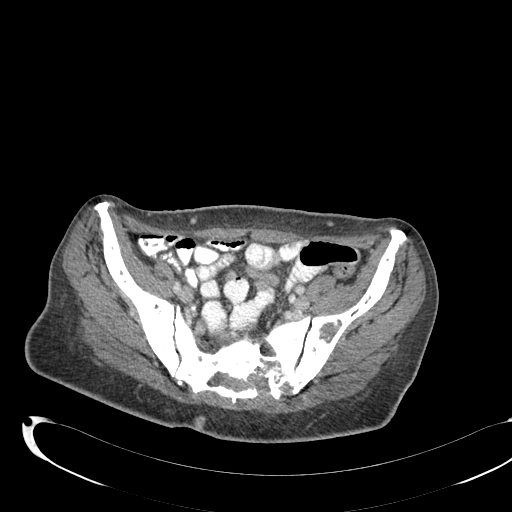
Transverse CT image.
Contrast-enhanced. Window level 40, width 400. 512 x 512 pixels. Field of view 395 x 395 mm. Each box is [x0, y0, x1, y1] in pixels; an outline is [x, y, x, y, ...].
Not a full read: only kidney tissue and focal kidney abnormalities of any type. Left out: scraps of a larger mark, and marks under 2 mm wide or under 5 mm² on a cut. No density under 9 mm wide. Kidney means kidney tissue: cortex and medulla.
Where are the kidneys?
The slice lies below the level of the kidneys, by about 7 cm; no kidney tissue is cut.
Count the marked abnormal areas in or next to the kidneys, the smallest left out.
None.